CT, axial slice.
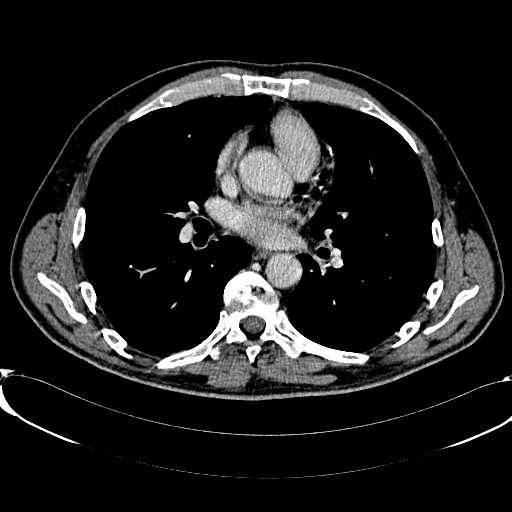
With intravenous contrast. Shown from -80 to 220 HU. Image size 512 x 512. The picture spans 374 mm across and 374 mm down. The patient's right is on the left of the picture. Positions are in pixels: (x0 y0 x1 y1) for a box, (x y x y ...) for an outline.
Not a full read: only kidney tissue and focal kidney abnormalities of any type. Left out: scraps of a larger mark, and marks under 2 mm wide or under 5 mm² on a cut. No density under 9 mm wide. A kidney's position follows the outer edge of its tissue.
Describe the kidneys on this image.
The slice lies above the level of the kidneys, by roughly 12 cm; no kidney tissue is cut.